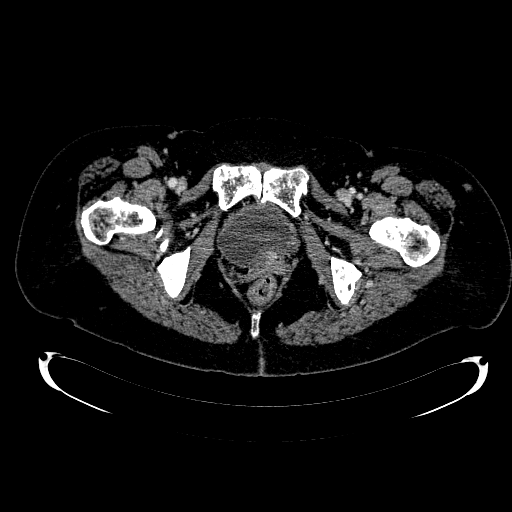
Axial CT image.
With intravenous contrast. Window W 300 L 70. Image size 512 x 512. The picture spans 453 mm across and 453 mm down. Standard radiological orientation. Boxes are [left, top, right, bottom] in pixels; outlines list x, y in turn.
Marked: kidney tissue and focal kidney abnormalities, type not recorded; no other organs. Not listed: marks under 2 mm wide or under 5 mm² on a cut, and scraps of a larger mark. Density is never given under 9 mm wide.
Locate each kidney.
No kidney is on this slice, which lies about 18 cm below the level of the kidneys.
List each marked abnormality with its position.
None.